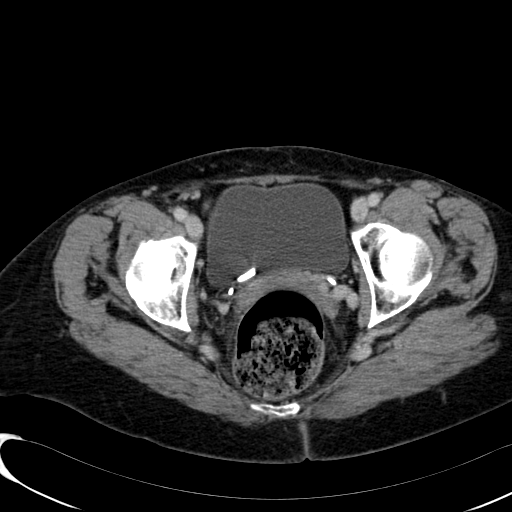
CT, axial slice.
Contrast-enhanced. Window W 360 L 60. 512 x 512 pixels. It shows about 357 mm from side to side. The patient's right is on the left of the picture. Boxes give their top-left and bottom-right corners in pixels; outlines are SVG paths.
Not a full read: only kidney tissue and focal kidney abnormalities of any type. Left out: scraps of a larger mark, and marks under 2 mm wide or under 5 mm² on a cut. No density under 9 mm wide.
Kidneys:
The slice lies below the level of the kidneys, by about 15 cm; no kidney tissue is cut.